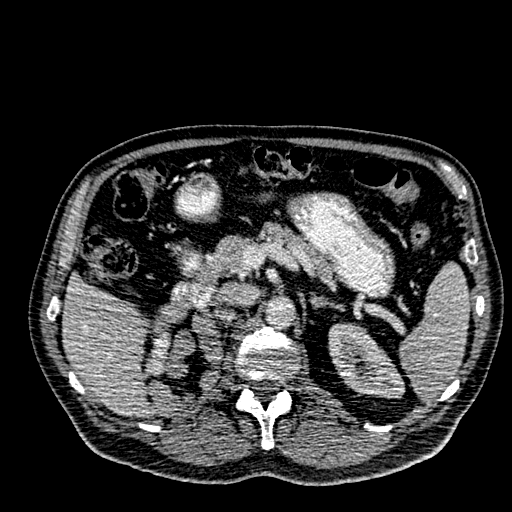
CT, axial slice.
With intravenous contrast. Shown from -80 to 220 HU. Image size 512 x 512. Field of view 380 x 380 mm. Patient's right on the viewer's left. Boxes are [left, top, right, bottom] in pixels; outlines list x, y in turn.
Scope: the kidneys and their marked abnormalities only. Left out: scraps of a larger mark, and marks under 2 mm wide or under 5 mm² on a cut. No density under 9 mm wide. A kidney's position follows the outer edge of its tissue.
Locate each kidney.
The right renal parenchyma is at [216, 307, 235, 325]; the outlined structure lies near the midline and may not be kidney. The left renal parenchyma is at [327, 322, 406, 400], cut through its upper pole.
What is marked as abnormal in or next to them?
No focal abnormality is marked in either kidney on this image.